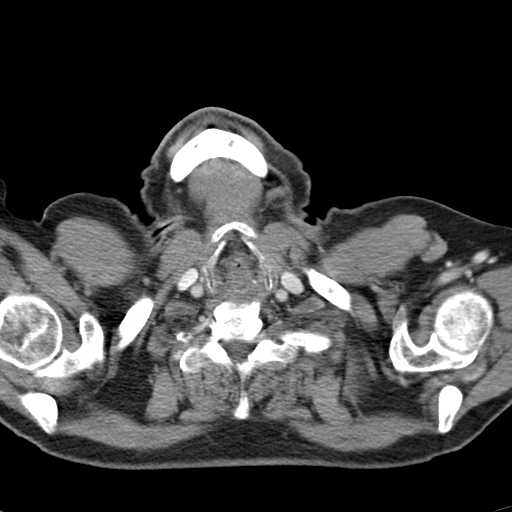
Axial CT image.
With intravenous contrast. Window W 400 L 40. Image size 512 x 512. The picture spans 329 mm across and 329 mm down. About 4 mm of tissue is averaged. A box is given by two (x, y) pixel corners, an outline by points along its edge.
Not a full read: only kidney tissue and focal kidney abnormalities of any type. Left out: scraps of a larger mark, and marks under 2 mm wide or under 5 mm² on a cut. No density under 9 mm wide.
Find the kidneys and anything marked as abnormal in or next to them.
No kidney is on this slice, which lies roughly 24 cm above the level of the kidneys.